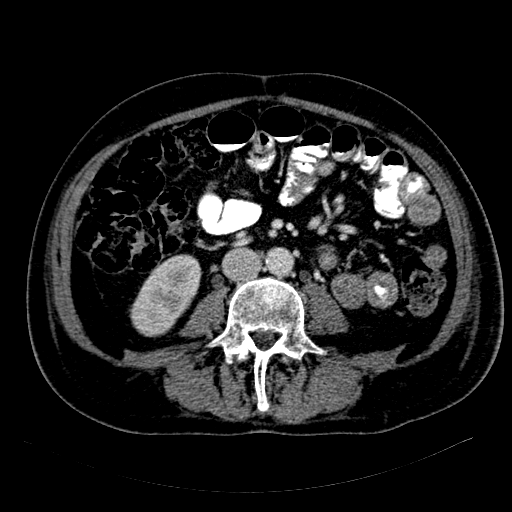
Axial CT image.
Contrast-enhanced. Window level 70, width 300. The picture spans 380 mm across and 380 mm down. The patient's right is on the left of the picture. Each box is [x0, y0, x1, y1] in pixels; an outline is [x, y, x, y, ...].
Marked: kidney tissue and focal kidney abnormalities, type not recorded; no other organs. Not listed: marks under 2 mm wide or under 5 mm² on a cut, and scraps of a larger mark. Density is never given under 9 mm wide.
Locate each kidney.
Right kidney tissue: outline [178, 255, 186, 255, 196, 259, 197, 263, 199, 263, 201, 280, 199, 280, 199, 284, 189, 304, 171, 329, 158, 336, 145, 336, 137, 330, 132, 320, 131, 322, 132, 306, 137, 300, 140, 294, 140, 290, 142, 292, 143, 291, 144, 283, 149, 280, 151, 276, 163, 264, 162, 263]; the slice crosses its lower pole. The left kidney is not seen on this cut.
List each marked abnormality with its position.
The right kidney shows no marked focal lesion here.